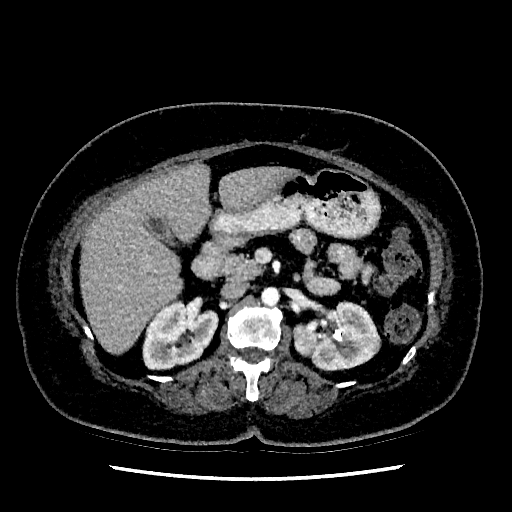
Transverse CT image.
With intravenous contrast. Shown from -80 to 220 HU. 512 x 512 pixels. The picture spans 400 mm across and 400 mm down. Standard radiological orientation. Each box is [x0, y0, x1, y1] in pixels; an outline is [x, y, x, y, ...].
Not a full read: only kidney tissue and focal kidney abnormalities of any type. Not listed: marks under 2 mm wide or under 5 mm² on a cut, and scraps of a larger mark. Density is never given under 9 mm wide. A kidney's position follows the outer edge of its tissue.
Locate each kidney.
Right kidney tissue: [141, 299, 220, 372]. Left kidney [292, 300, 382, 372], cut through its middle third.
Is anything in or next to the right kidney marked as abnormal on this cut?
No. No focal abnormality is marked in the right kidney on this image.
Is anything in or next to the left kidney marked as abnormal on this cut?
No. The left kidney shows no marked abnormality here.